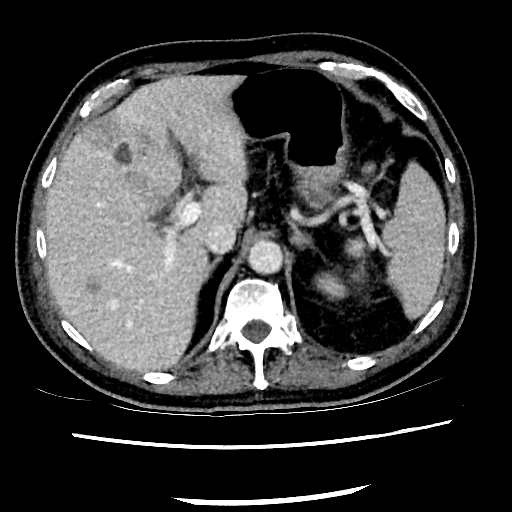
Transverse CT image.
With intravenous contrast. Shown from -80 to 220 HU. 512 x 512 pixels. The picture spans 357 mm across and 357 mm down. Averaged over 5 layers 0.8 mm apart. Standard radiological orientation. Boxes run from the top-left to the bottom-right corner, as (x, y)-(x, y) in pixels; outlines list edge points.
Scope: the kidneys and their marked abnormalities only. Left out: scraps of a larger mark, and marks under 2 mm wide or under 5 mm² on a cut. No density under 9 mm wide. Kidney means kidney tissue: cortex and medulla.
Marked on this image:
No right kidney on this image. Left kidney tissue: in two parts, outline (321, 274) (331, 274) (334, 277) (336, 277) (344, 285) (344, 295) (343, 297) (331, 297) (330, 295) (323, 293) (322, 291) (318, 290) (316, 284) (316, 278) (319, 277) and (345, 238)-(365, 257).